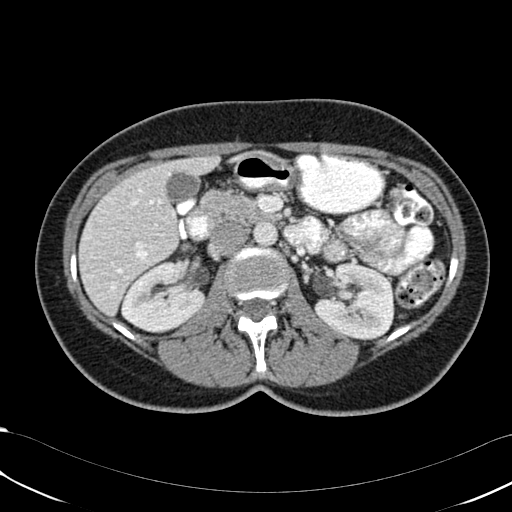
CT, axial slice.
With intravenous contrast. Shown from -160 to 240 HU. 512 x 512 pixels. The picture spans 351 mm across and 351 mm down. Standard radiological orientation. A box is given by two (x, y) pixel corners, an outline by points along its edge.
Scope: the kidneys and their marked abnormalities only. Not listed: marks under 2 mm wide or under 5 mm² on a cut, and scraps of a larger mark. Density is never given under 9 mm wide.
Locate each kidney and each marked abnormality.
The right renal parenchyma is at (119, 259)-(205, 335), at the level of its middle third. The left renal parenchyma is at (314, 262)-(395, 341); the slice crosses its middle third.
No lesion is recorded in the right kidney on this cut.